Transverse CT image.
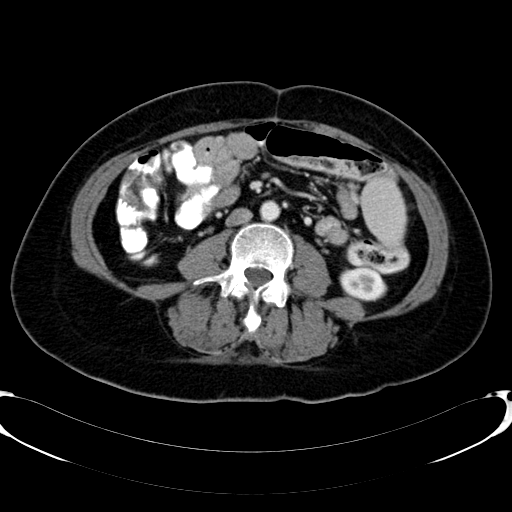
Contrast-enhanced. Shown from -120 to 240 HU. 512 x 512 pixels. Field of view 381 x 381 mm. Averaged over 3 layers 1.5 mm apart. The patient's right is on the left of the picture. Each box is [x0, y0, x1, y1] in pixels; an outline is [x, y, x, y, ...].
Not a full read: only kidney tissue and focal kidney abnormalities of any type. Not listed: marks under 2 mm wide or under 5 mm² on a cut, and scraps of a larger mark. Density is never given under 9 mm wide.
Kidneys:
The right kidney is not seen on this cut. The left renal parenchyma is at [338, 266, 389, 303], cut through its lower pole.
No focal abnormality is marked in the left kidney on this image.